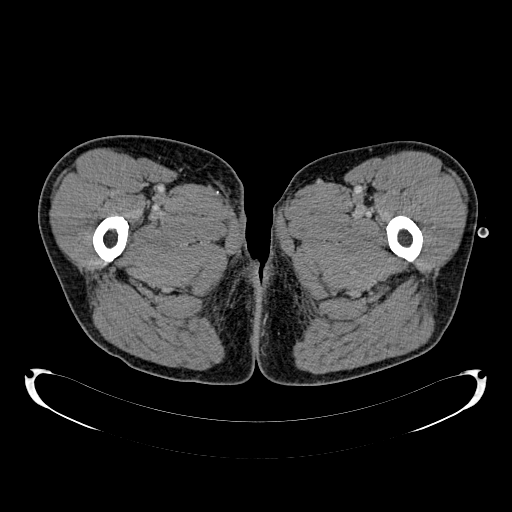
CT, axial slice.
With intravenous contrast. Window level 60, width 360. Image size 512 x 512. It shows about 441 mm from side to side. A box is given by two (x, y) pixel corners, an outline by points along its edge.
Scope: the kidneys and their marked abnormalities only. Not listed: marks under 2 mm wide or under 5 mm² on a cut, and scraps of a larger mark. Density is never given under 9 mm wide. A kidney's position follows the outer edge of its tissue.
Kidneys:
The slice lies below the level of the kidneys, by about 24 cm; no kidney tissue is cut.